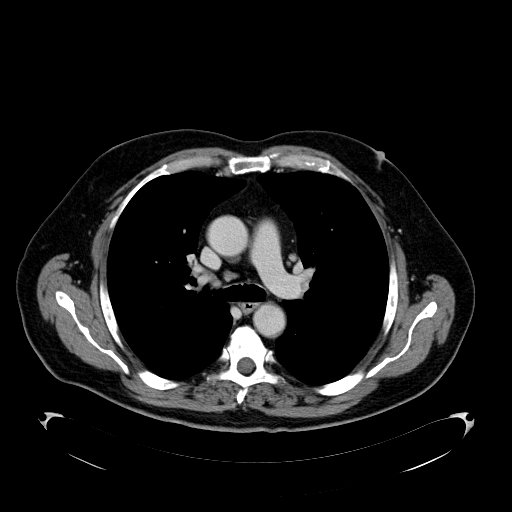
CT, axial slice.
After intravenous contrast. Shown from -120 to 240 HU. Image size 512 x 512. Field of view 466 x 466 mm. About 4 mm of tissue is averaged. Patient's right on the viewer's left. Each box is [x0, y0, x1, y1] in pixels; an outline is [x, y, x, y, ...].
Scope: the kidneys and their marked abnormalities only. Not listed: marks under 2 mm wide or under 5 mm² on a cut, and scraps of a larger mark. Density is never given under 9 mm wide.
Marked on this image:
The slice lies above the level of the kidneys, by roughly 21 cm; no kidney tissue is cut.